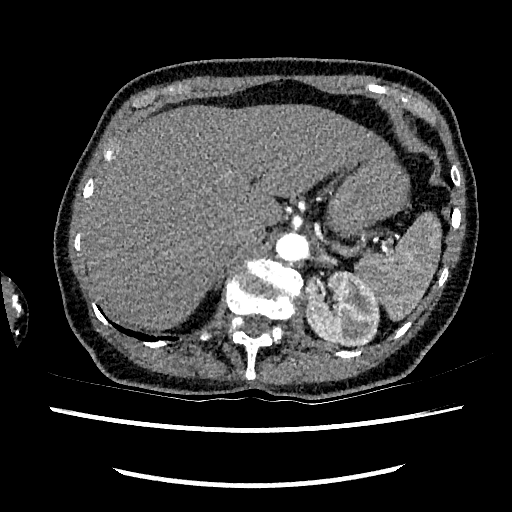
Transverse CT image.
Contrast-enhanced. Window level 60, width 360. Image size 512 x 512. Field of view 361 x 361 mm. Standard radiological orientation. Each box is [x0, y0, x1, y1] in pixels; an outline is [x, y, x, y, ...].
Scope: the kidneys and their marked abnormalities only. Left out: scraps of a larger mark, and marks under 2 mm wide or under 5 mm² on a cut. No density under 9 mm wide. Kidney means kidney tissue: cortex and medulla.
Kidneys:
The right kidney is not seen on this cut. Left kidney tissue: [303, 269, 381, 348]; the slice crosses its mid portion.
No focal abnormality is marked in the left kidney on this image.